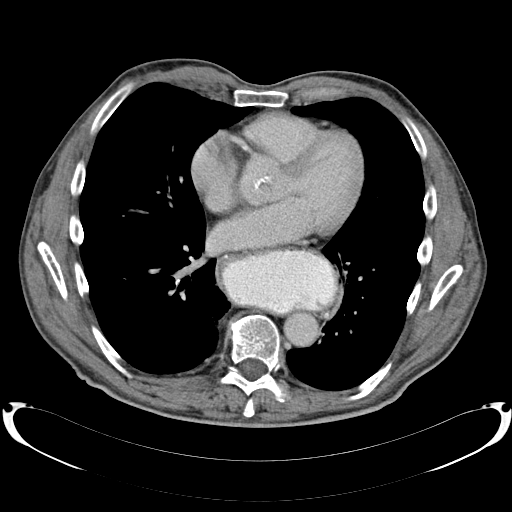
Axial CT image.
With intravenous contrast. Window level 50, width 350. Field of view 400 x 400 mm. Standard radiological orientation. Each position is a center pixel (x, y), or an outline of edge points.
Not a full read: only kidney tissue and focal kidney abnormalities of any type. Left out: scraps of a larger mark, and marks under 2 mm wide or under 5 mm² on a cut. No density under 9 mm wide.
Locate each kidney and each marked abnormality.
No kidney is on this slice, which lies about 5 cm above the level of the kidneys.